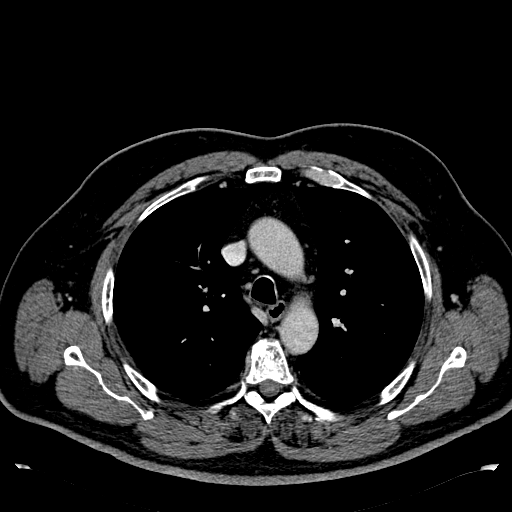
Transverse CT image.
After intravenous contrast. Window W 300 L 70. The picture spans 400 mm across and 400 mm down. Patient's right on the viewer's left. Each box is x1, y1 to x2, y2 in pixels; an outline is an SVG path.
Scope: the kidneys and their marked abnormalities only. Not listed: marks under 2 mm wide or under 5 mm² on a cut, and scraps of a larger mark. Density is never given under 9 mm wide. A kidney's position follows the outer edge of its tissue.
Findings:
This slice is roughly 19 cm above the level of the kidneys and shows no kidney.